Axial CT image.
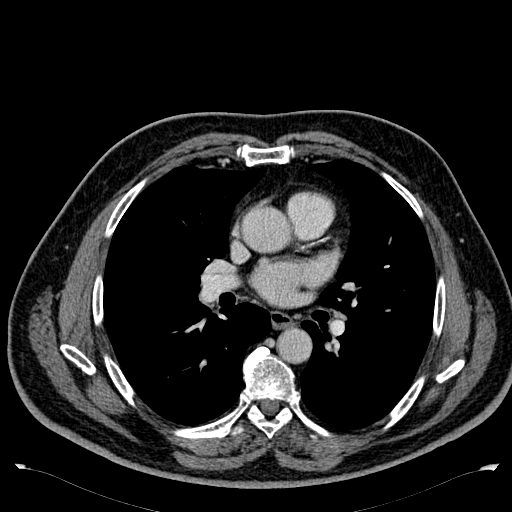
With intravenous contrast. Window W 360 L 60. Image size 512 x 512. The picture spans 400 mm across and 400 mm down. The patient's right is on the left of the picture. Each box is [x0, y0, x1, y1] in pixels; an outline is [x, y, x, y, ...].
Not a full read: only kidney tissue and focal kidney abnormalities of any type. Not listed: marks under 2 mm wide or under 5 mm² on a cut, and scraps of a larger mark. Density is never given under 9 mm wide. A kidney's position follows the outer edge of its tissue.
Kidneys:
The slice lies above the level of the kidneys, by roughly 13 cm; no kidney tissue is cut.